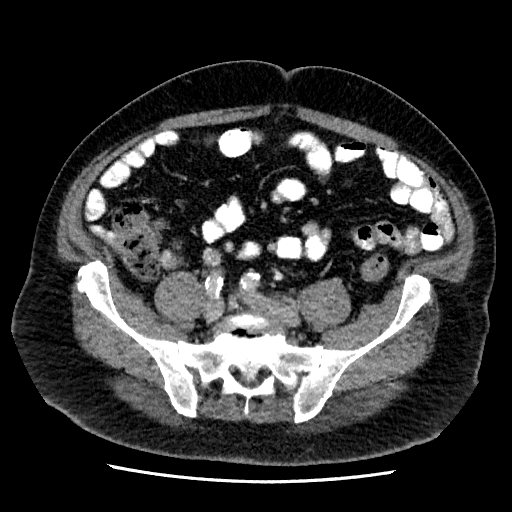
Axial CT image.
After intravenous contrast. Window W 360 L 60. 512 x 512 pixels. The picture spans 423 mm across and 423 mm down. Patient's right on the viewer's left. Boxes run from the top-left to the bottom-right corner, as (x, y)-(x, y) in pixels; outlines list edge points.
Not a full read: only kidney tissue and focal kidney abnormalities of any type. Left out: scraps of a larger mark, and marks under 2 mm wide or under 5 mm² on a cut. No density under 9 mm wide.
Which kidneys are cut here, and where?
No kidney is on this slice, which lies roughly 4 cm below the level of the kidneys.
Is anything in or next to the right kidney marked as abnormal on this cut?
No.
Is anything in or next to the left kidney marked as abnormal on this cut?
No.